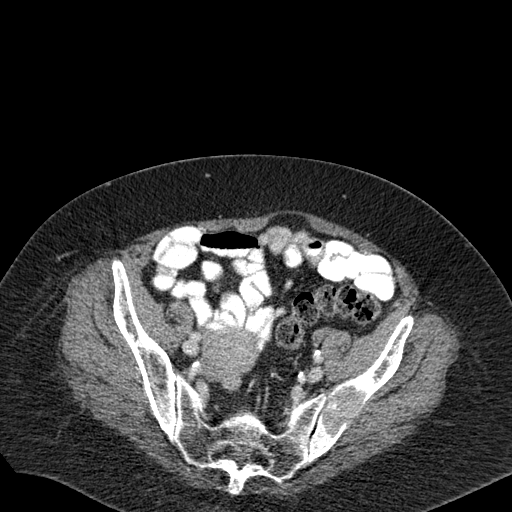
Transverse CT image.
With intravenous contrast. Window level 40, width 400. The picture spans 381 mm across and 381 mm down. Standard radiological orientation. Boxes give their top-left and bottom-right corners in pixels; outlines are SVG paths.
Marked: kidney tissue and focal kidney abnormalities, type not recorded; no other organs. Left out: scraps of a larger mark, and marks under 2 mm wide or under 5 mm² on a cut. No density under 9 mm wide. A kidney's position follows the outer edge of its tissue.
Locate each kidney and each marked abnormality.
The slice lies below the level of the kidneys, by roughly 9 cm; no kidney tissue is cut.